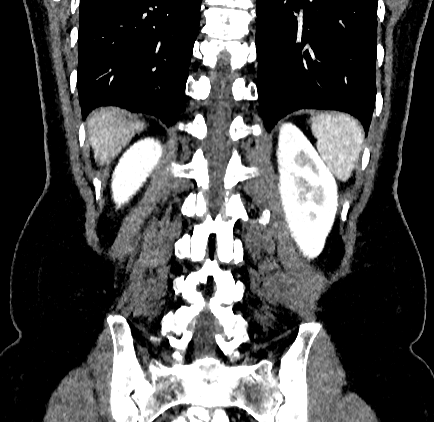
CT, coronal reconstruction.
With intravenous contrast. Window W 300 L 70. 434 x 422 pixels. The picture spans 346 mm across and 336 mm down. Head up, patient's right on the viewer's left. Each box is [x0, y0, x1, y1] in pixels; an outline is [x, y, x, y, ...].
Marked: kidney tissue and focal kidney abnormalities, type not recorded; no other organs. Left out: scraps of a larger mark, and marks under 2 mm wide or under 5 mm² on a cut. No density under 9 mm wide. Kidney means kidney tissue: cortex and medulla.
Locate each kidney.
Right kidney tissue: outline [146, 138, 156, 139, 161, 143, 163, 146, 162, 158, 155, 169, 149, 175, 144, 184, 132, 195, 126, 197, 127, 198, 131, 198, 130, 201, 114, 201, 113, 186, 111, 183, 116, 170, 117, 163, 131, 146, 136, 144, 140, 140]. Left kidney tissue: outline [287, 125, 293, 125, 300, 128, 302, 133, 316, 151, 321, 161, 332, 173, 336, 180, 338, 200, 336, 205, 336, 213, 334, 215, 334, 222, 330, 225, 330, 231, 327, 234, 325, 248, 320, 254, 318, 254, 315, 257, 307, 257, 302, 254, 299, 248, 299, 244, 296, 240, 296, 235, 292, 230, 291, 225, 285, 221, 283, 205, 280, 200, 281, 186, 280, 175, 278, 173, 278, 151, 279, 141, 282, 135, 282, 128].
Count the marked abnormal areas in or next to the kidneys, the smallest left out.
None.
No lesion is recorded in either kidney on this cut.